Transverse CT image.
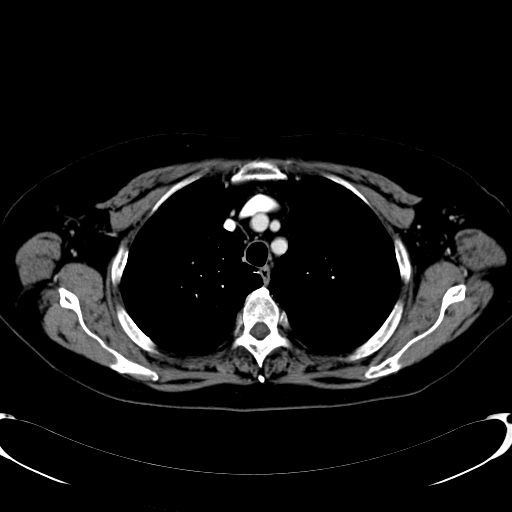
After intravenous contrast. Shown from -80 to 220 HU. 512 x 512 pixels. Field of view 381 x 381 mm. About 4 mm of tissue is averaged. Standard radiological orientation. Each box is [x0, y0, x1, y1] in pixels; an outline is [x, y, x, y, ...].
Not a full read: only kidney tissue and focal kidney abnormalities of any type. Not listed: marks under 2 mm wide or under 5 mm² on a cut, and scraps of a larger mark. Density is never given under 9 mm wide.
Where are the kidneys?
No kidney is on this slice, which lies about 21 cm above the level of the kidney.
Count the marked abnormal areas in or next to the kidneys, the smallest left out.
None.